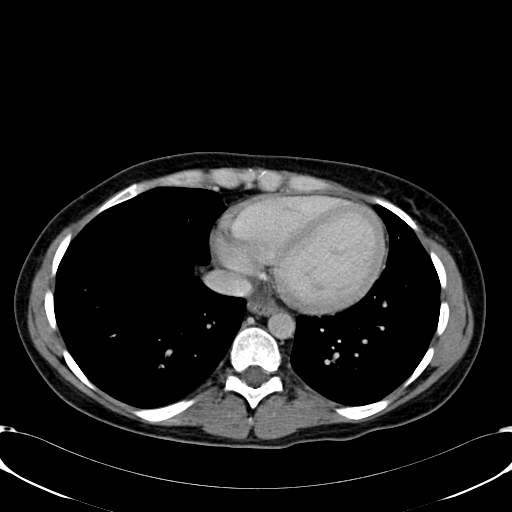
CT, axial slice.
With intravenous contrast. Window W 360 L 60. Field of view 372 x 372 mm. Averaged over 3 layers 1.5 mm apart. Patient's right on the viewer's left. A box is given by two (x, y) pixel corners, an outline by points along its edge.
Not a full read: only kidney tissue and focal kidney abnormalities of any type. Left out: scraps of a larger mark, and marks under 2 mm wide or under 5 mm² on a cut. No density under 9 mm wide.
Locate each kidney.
No kidney is on this slice, which lies roughly 5 cm above the level of the kidneys.
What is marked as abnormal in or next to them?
None.